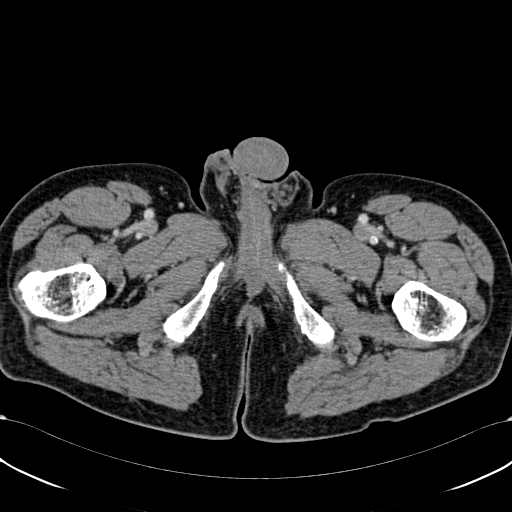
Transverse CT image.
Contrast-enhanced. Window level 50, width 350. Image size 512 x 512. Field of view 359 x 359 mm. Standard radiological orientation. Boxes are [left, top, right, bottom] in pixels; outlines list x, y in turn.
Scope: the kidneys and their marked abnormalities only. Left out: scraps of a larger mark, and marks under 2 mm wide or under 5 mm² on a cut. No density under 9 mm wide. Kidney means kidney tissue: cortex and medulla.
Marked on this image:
The slice lies below the level of the kidneys, by about 22 cm; no kidney tissue is cut.